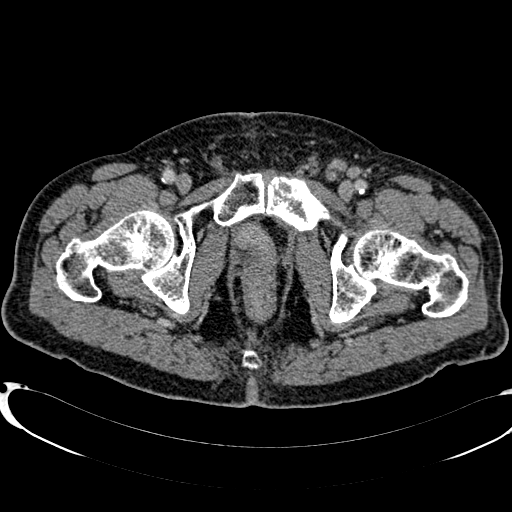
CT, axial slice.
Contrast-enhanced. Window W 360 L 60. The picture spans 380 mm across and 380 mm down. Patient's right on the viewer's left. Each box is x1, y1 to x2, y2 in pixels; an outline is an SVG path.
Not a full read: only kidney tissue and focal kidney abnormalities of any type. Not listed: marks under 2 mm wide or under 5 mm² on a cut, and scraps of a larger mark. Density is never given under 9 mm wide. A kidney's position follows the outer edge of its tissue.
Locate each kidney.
No kidney is on this slice, which lies about 16 cm below the level of the kidney.
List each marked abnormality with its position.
None.